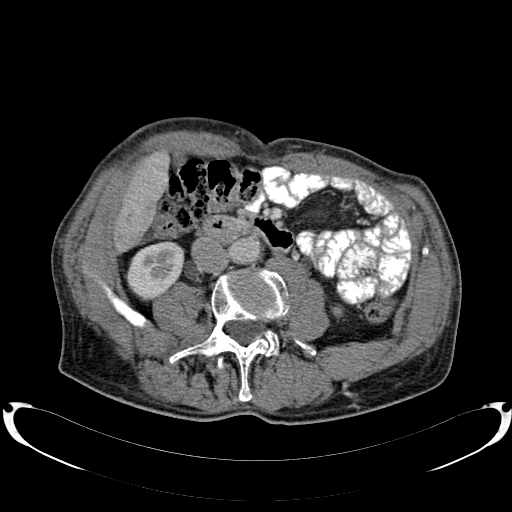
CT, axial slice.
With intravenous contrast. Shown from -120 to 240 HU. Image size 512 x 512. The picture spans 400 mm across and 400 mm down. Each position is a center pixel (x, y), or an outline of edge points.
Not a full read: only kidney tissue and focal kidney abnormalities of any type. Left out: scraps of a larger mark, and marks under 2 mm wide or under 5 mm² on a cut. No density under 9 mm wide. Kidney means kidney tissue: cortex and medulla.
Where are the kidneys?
Right kidney tissue: outline (163, 242) (172, 242) (178, 244) (182, 248) (182, 270) (180, 271) (177, 280) (165, 292) (155, 298) (152, 298) (151, 300) (143, 300) (129, 287) (127, 278) (129, 268) (131, 267) (133, 257) (143, 248) (151, 246) (152, 244), cut through its lower third. Left kidney center (337, 312).
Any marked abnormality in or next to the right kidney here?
No. The right kidney shows no marked lesion here.
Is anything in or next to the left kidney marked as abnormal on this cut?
No. The left kidney shows no marked lesion here.